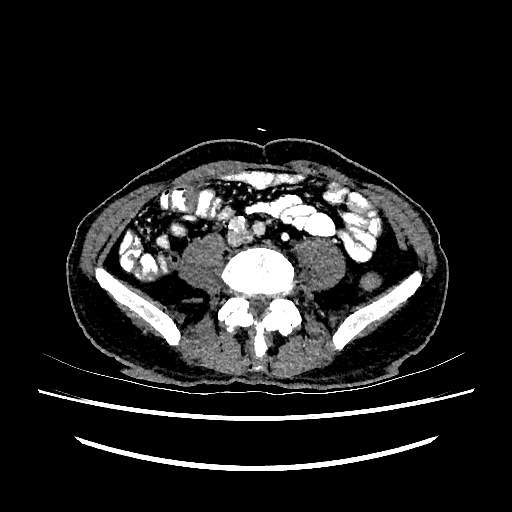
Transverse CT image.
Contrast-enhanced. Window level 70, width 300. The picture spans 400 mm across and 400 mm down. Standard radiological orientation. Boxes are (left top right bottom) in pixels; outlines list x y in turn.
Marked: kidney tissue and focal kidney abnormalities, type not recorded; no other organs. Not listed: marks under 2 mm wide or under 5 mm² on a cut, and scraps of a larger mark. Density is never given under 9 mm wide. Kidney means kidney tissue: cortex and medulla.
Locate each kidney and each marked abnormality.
The slice lies below the level of the kidneys, by about 3 cm; no kidney tissue is cut.